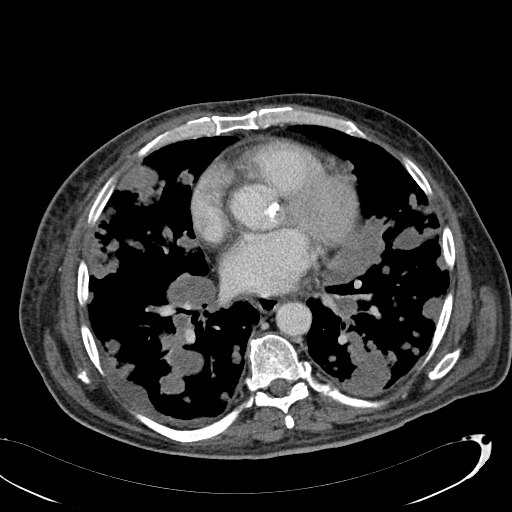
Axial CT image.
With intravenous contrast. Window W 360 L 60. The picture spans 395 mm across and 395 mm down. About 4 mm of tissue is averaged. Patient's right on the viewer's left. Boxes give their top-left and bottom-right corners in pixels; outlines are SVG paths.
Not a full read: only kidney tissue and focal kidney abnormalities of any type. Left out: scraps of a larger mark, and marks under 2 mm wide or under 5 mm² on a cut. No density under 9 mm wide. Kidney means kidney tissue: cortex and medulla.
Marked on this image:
The slice lies above the level of the kidneys, by roughly 9 cm; no kidney tissue is cut.